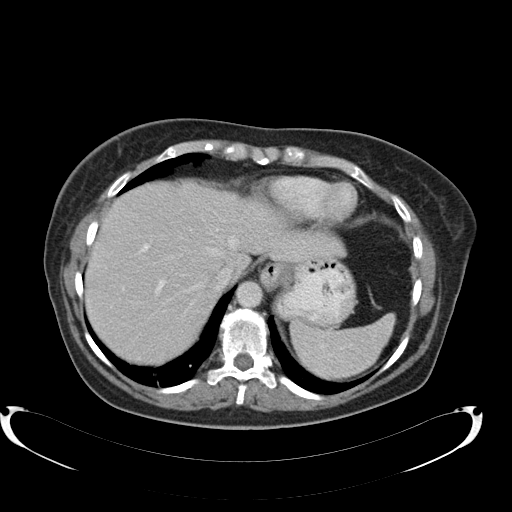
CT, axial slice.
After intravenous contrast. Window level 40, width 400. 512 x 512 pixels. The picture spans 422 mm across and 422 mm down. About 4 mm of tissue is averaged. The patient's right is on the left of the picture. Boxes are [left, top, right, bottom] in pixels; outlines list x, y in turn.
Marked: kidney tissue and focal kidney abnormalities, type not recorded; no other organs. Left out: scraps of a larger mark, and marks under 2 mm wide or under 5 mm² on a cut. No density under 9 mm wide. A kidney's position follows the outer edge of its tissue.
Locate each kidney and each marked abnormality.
The slice lies above the level of the kidneys, by roughly 4 cm; no kidney tissue is cut.